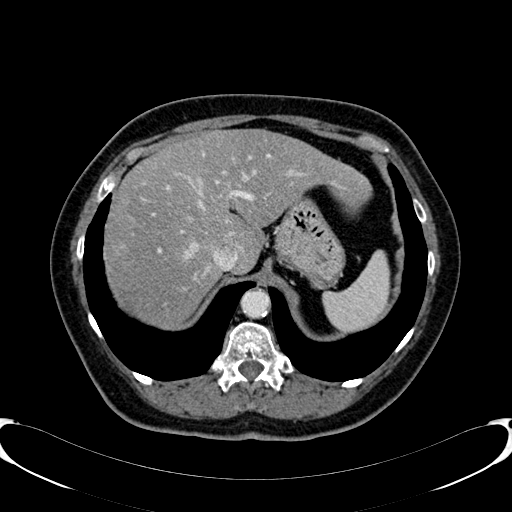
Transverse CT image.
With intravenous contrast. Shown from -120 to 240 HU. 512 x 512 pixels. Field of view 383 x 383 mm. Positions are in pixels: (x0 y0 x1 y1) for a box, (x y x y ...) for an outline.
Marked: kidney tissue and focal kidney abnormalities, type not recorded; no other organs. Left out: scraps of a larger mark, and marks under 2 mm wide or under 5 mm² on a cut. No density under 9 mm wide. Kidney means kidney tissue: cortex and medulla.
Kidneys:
The slice lies above the level of the kidneys, by less than 3 cm; no kidney tissue is cut.